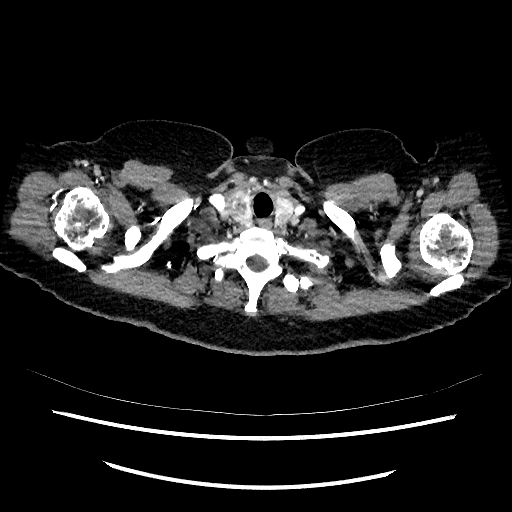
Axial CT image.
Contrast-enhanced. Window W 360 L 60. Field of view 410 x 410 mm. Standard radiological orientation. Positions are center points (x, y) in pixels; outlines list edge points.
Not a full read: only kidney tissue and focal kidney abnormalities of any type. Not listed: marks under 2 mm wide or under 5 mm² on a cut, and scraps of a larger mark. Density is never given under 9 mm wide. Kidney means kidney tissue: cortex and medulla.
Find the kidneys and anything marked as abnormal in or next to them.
This slice is about 25 cm above the level of the kidneys and shows no kidney.